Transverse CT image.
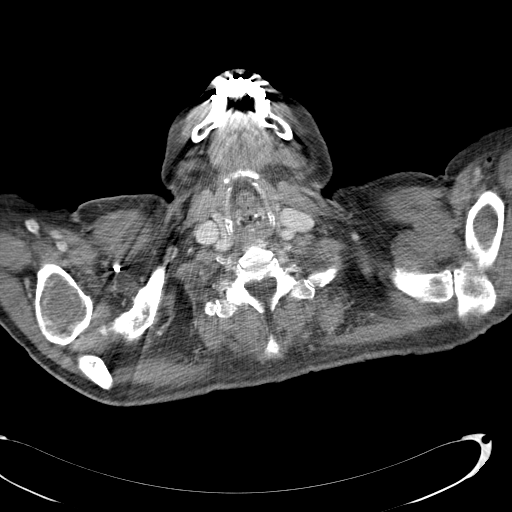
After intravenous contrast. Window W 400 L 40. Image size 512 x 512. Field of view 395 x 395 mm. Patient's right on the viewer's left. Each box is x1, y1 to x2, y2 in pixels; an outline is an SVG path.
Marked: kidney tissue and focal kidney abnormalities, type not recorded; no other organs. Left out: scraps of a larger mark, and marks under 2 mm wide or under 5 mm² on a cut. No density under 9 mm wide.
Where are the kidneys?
The slice lies above the level of the kidneys, by roughly 26 cm; no kidney tissue is cut.
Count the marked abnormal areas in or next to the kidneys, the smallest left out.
None.